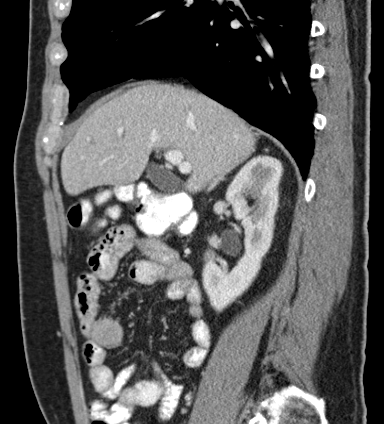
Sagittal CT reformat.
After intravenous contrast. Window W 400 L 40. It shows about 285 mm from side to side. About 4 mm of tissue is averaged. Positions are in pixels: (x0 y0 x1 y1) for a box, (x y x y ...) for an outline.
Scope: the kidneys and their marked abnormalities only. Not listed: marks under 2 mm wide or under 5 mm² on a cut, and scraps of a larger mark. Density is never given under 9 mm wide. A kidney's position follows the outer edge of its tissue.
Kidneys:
The right renal parenchyma is at (201 154 284 310).
No focal abnormality is recorded in the right kidney on this cut.